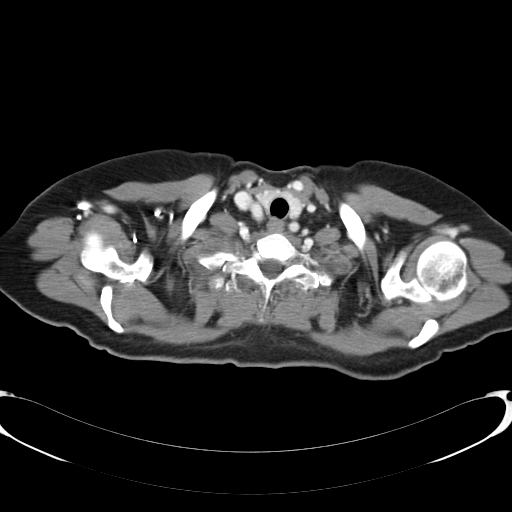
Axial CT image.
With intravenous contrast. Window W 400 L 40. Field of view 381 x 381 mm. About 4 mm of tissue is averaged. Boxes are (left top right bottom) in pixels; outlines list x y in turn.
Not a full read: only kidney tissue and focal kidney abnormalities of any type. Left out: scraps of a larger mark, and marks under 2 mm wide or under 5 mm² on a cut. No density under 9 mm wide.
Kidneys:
This slice is about 21 cm above the level of the kidneys and shows no kidney.